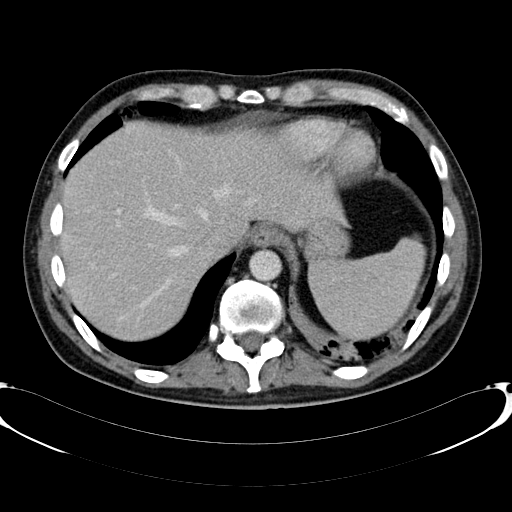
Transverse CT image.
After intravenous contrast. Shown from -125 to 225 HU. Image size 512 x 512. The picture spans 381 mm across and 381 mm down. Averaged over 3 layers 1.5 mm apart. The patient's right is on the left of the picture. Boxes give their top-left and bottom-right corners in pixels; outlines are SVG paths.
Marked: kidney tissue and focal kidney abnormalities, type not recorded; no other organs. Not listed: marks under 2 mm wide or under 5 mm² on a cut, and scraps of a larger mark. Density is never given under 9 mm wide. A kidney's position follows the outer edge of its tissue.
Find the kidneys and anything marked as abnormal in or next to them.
No kidney is on this slice, which lies about 3 cm above the level of the kidneys.